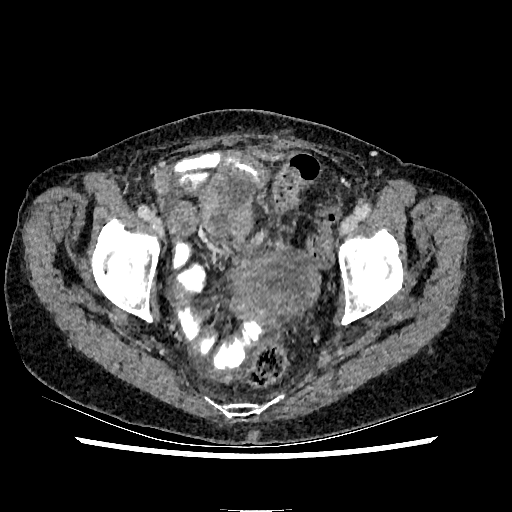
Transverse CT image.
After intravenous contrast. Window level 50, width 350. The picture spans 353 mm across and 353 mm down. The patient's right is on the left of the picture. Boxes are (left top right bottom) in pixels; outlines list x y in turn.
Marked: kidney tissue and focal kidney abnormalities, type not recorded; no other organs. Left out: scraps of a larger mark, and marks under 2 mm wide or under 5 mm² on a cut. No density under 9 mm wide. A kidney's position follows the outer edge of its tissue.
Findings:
No kidney is on this slice, which lies about 13 cm below the level of the kidneys.